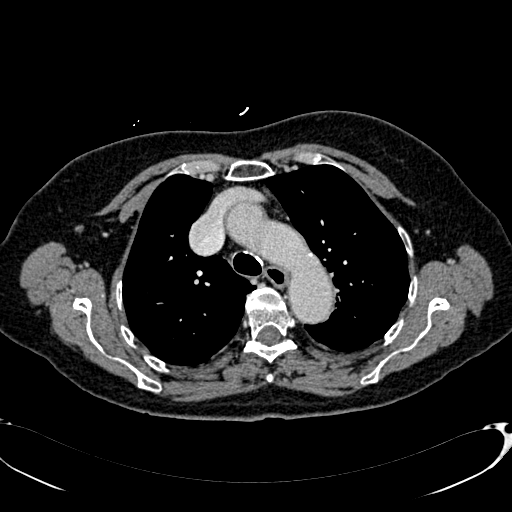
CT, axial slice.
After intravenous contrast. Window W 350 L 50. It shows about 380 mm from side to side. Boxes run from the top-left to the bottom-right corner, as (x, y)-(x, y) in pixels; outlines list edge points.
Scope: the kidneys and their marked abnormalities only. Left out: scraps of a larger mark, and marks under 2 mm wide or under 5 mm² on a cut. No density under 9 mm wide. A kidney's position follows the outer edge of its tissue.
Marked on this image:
The slice lies above the level of the kidneys, by about 20 cm; no kidney tissue is cut.